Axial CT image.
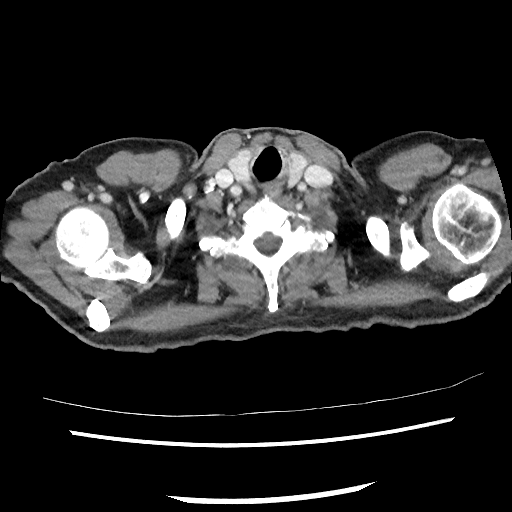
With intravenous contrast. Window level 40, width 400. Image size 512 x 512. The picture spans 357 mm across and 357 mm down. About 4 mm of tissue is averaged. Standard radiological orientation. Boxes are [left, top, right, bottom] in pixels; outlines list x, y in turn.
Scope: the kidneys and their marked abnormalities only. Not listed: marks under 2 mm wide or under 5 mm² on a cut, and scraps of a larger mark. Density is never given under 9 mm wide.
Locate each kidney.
This slice is roughly 26 cm above the level of the kidneys and shows no kidney.
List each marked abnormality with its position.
None.